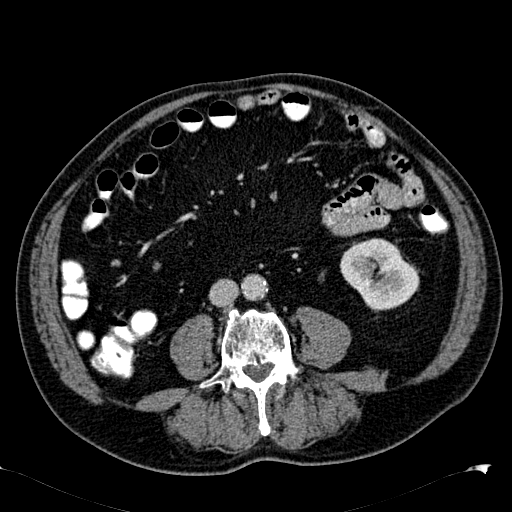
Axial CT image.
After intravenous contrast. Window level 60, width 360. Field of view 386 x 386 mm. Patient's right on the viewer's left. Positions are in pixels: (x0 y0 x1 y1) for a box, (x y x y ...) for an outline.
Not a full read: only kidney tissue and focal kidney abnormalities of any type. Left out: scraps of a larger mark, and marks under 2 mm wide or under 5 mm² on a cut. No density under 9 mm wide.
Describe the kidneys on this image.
The right kidney is absent. Left kidney tissue: (339 237 421 312), cut through its lower pole.
No abnormality is recorded in the left kidney on this cut.